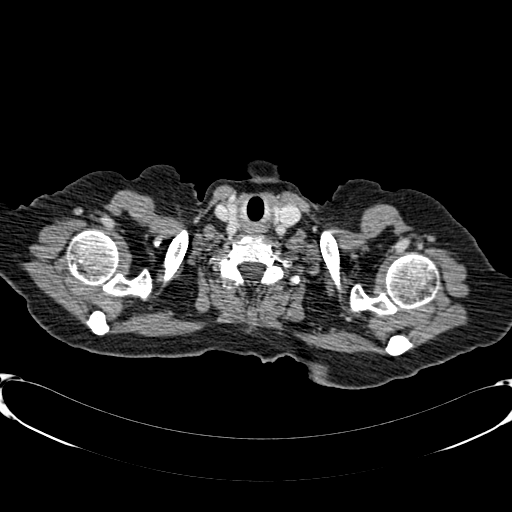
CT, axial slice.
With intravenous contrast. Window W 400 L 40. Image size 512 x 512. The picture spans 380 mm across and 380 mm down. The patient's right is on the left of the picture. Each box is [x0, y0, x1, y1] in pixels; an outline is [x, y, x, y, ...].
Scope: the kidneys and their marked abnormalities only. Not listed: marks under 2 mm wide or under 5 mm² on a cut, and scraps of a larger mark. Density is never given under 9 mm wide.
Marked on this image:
This slice is roughly 31 cm above the level of the kidney and shows no kidney.